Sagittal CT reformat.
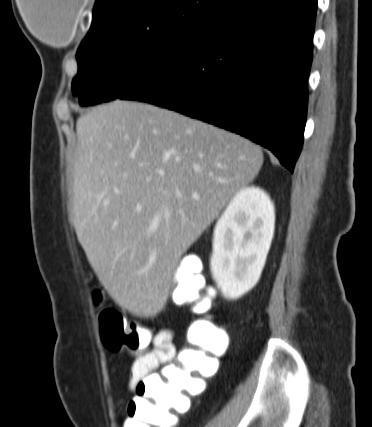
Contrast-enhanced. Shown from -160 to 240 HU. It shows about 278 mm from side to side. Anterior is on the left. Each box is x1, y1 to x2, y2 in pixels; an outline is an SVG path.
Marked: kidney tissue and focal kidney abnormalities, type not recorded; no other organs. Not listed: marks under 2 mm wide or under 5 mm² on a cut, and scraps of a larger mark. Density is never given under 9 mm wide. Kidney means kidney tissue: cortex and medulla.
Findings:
Right kidney tissue: x1=209 y1=184 x2=277 y2=301.
The right kidney shows no marked focal lesion here.